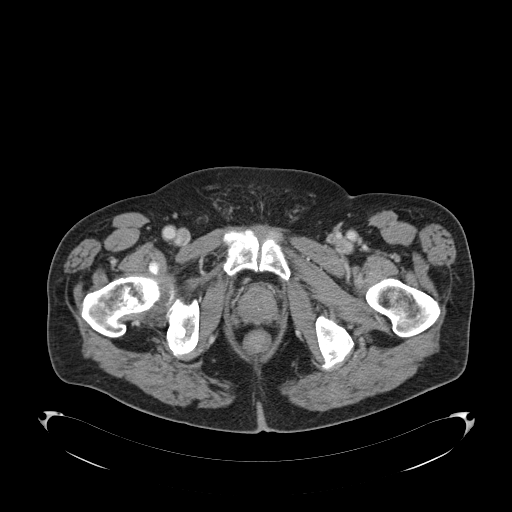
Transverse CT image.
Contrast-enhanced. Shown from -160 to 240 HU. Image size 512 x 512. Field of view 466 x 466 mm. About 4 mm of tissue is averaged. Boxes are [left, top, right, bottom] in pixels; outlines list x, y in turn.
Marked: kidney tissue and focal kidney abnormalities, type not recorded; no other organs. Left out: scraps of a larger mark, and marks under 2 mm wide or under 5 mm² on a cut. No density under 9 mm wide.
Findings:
The slice lies below the level of the kidneys, by about 24 cm; no kidney tissue is cut.